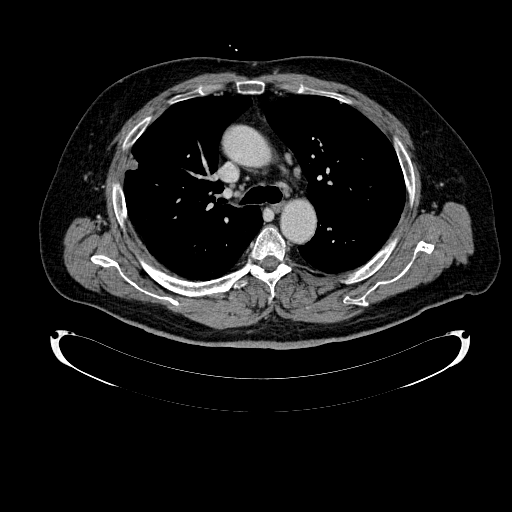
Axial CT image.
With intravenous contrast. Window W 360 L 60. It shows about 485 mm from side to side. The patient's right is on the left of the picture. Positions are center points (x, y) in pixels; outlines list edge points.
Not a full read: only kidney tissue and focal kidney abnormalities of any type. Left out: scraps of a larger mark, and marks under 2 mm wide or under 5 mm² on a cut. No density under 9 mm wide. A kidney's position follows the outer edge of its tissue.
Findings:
The slice lies above the level of the kidneys, by about 18 cm; no kidney tissue is cut.